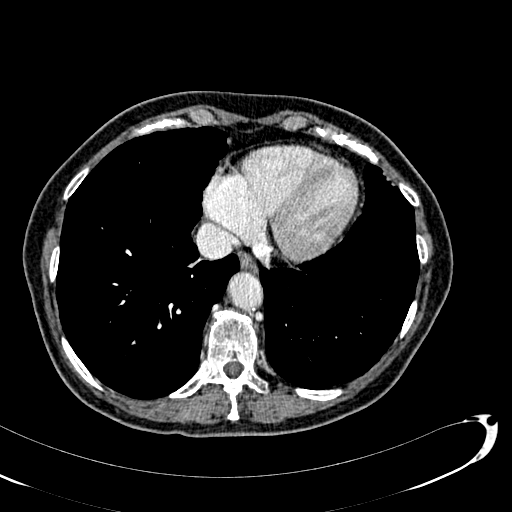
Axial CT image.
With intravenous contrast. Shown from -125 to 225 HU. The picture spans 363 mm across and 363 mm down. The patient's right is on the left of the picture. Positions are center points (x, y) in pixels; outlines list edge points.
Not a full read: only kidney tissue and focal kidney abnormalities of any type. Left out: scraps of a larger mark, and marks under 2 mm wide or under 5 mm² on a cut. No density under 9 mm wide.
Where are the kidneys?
This slice is roughly 6 cm above the level of the kidneys and shows no kidney.
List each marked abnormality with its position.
None.